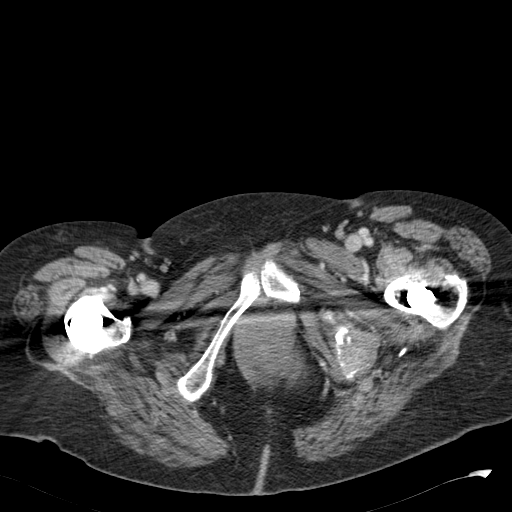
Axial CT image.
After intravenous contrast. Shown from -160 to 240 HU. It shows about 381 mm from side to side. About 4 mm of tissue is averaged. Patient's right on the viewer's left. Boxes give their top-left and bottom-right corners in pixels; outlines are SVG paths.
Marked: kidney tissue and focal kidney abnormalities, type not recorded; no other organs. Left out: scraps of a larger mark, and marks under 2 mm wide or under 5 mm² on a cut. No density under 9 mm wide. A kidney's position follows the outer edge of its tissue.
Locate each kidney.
This slice is roughly 18 cm below the level of the kidneys and shows no kidney.
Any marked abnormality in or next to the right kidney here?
No.
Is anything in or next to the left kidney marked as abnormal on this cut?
No.